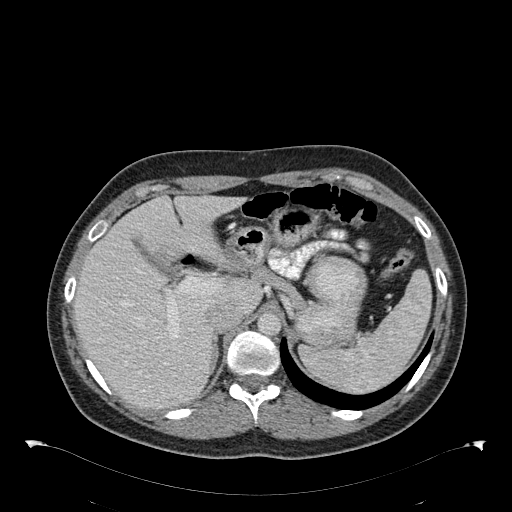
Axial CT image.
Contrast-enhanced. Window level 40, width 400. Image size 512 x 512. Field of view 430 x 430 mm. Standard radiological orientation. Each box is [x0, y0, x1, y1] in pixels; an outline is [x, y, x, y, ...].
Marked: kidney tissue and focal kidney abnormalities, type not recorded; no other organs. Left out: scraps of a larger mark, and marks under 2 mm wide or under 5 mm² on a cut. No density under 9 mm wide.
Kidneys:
The slice lies above the level of the kidneys, by less than 3 cm; no kidney tissue is cut.